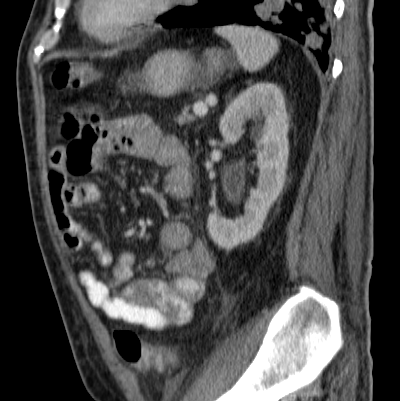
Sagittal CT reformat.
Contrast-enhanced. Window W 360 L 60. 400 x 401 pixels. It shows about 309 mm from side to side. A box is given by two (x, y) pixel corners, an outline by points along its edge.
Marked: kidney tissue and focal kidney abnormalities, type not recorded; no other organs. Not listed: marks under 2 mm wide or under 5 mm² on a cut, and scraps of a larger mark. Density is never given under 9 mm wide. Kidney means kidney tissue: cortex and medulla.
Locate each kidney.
Left kidney (206, 80)-(291, 253).
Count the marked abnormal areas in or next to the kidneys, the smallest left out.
None.
No focal abnormality is marked in the left kidney on this image.